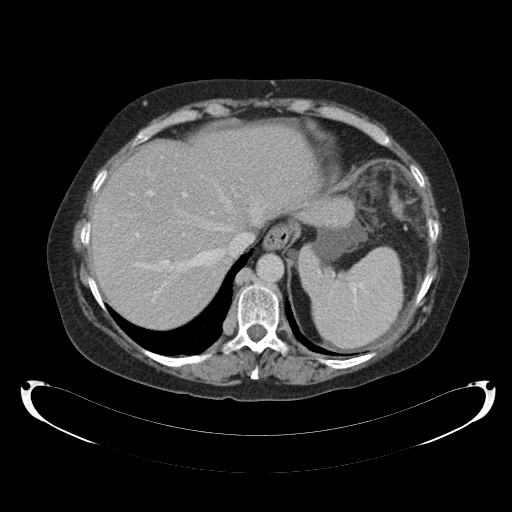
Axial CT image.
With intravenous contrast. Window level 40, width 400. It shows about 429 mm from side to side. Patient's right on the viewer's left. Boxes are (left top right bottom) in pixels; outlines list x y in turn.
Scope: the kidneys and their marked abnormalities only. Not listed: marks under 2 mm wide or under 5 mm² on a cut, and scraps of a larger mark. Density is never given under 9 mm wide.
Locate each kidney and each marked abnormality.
The slice lies above the level of the kidney, by about 4 cm; no kidney tissue is cut.